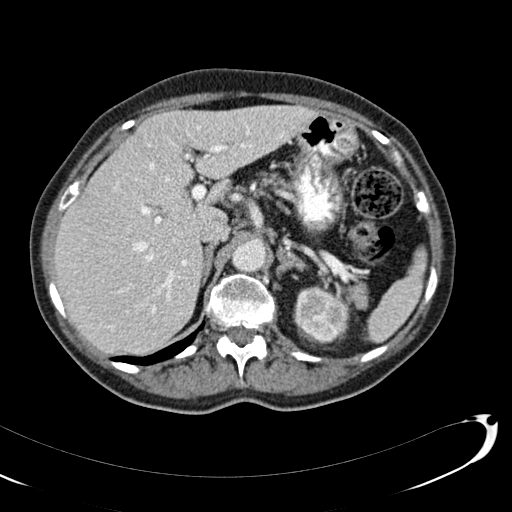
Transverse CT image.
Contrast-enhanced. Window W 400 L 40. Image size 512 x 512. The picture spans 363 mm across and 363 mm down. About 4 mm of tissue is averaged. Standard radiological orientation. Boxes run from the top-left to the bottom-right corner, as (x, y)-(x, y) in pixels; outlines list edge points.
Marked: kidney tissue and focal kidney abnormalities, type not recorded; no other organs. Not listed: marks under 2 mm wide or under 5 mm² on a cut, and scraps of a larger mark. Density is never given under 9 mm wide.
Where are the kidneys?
No right kidney on this image. Left kidney (293, 286)-(350, 345), cut through its upper pole.
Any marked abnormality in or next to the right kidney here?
No.
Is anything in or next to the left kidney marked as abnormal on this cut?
No. The left kidney shows no marked focal lesion here.